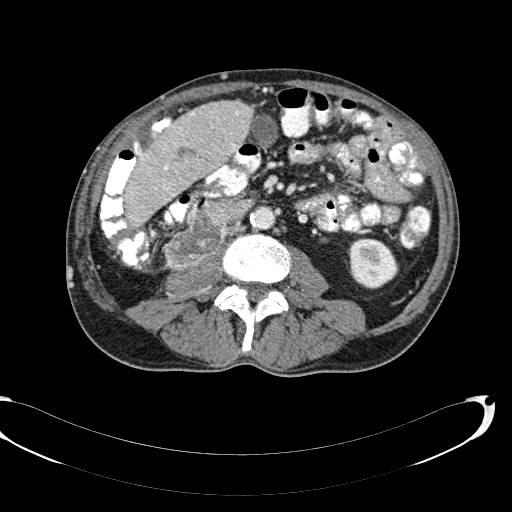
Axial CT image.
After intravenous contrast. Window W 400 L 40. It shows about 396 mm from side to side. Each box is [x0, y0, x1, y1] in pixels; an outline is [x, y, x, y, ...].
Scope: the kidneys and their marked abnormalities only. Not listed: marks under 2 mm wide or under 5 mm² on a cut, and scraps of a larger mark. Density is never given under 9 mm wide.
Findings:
The right kidney is not seen on this cut. The left renal parenchyma is at [348, 237, 399, 290], at the level of its lower pole.
No focal abnormality is marked in the left kidney on this image.